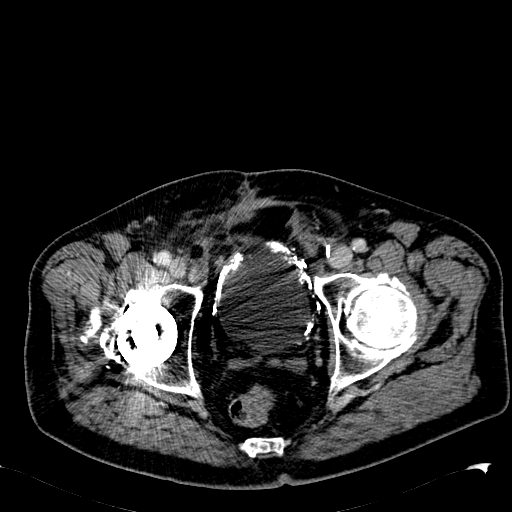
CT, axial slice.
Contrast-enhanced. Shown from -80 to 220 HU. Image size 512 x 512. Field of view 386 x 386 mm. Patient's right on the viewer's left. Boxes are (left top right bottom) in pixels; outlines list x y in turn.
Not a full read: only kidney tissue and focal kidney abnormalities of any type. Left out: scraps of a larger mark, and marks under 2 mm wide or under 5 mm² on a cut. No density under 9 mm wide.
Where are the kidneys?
No kidney is on this slice, which lies about 13 cm below the level of the kidney.
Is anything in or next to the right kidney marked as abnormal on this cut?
No.
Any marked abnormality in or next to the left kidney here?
No.